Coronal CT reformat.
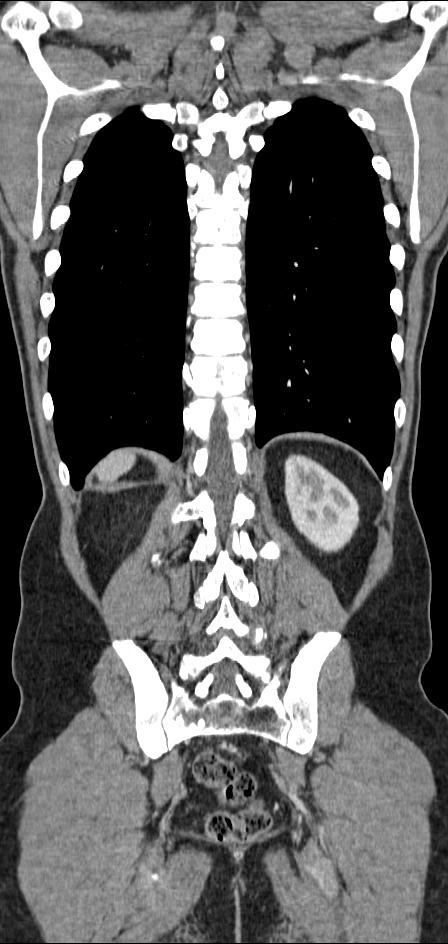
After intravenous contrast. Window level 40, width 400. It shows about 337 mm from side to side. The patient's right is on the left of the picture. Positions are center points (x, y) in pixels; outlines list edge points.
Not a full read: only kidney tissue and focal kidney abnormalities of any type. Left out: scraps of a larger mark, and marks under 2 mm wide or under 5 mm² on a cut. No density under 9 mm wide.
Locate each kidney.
No right kidney on this image. Left kidney tissue: outline (290, 455) (306, 455) (319, 465) (325, 467) (352, 493) (358, 505) (360, 520) (355, 528) (355, 534) (353, 538) (340, 548) (321, 548) (315, 543) (311, 542) (294, 525) (292, 521) (291, 508) (289, 505) (289, 501) (287, 499) (285, 481) (285, 461).
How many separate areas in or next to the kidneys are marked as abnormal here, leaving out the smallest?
None.
No focal abnormality is marked in the left kidney on this image.